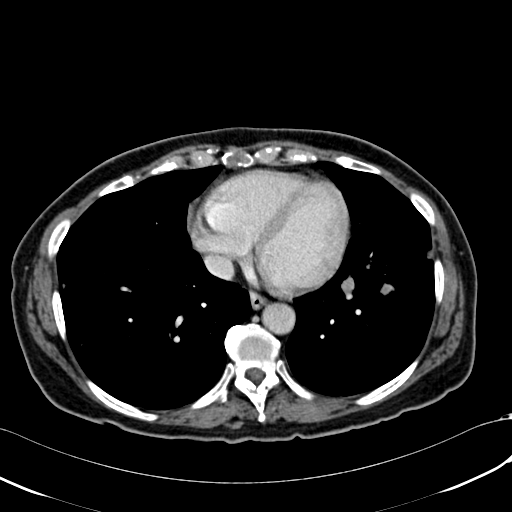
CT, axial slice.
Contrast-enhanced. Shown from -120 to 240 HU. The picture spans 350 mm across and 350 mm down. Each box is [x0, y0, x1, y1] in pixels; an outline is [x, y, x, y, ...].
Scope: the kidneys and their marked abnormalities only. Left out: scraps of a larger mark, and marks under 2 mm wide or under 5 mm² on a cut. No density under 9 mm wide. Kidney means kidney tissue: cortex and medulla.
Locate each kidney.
No kidney is on this slice, which lies roughly 9 cm above the level of the kidneys.
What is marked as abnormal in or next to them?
None.